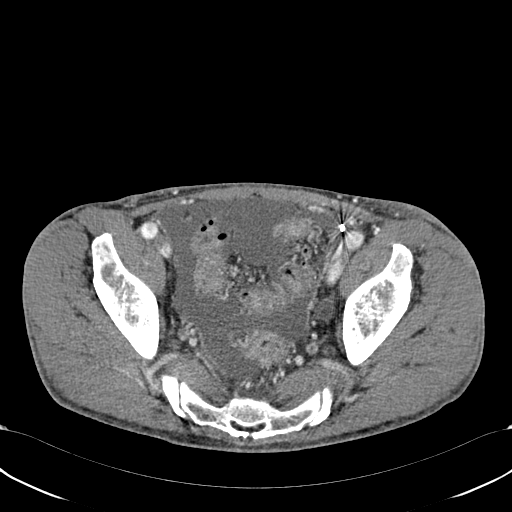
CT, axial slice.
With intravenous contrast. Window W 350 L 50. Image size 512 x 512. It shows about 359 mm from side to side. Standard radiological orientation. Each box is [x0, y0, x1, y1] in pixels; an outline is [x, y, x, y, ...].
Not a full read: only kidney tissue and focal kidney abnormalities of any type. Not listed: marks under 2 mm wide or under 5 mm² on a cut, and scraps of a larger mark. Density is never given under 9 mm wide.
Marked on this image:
This slice is about 11 cm below the level of the kidney and shows no kidney.